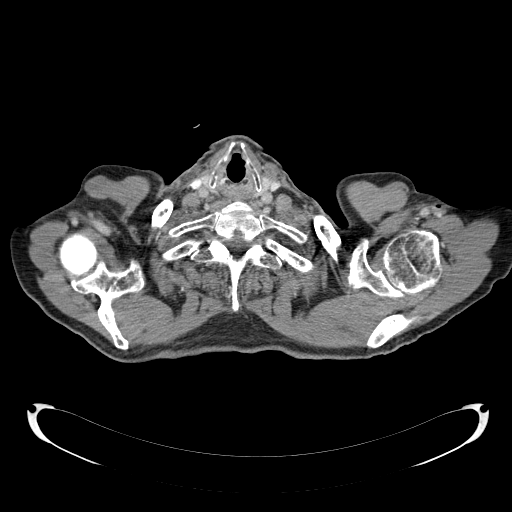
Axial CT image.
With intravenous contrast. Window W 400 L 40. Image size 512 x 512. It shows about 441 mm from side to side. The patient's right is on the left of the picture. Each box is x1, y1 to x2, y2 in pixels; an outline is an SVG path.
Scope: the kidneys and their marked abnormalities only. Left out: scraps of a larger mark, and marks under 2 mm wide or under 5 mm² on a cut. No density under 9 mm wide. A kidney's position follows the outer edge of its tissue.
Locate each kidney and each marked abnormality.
The slice lies above the level of the kidneys, by roughly 27 cm; no kidney tissue is cut.